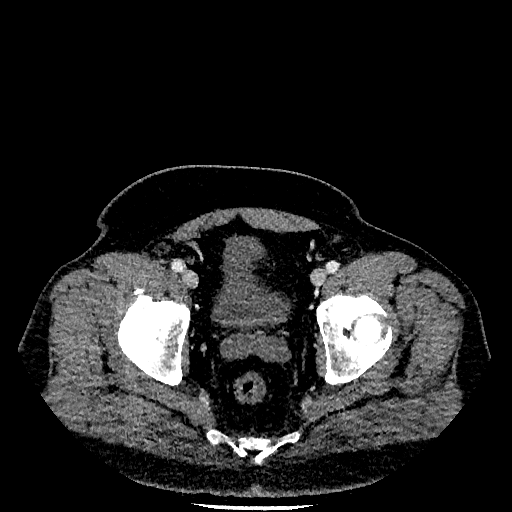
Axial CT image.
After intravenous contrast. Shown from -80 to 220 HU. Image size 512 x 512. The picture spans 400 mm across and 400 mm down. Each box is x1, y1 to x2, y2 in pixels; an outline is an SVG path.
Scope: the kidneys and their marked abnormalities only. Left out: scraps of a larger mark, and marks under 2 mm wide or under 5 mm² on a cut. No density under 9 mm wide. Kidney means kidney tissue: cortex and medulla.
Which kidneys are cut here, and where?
This slice is roughly 14 cm below the level of the kidney and shows no kidney.
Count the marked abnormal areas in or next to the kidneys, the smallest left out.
None.